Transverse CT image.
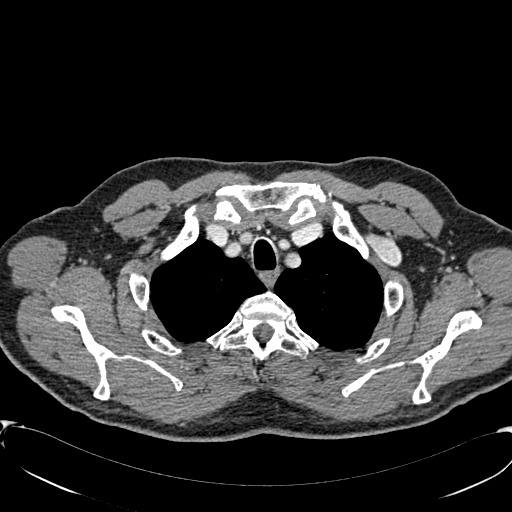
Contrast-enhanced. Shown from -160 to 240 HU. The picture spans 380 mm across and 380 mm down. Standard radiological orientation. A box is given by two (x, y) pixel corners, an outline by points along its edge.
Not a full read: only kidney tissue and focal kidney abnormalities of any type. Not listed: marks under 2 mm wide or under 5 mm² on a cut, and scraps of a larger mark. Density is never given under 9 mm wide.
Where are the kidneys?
The slice lies above the level of the kidney, by about 24 cm; no kidney tissue is cut.
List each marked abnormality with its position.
None.